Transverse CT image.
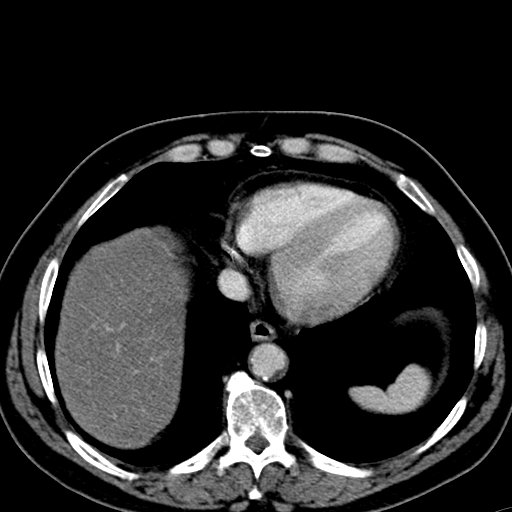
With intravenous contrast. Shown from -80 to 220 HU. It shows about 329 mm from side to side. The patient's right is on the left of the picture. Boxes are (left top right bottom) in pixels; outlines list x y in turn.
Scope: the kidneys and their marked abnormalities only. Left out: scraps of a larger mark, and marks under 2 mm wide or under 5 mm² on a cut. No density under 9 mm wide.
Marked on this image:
No kidney is on this slice, which lies about 4 cm above the level of the kidneys.